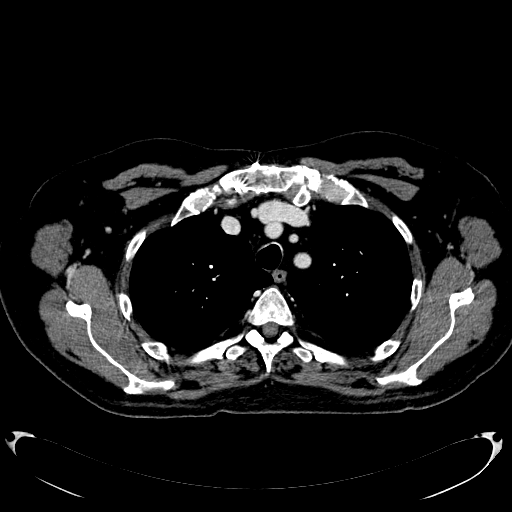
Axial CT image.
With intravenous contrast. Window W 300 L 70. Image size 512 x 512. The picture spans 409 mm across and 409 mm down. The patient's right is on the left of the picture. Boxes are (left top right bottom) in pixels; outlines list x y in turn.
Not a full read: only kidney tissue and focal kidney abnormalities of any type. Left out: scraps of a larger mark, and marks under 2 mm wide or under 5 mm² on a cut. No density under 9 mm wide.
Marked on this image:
No kidney is on this slice, which lies roughly 20 cm above the level of the kidneys.